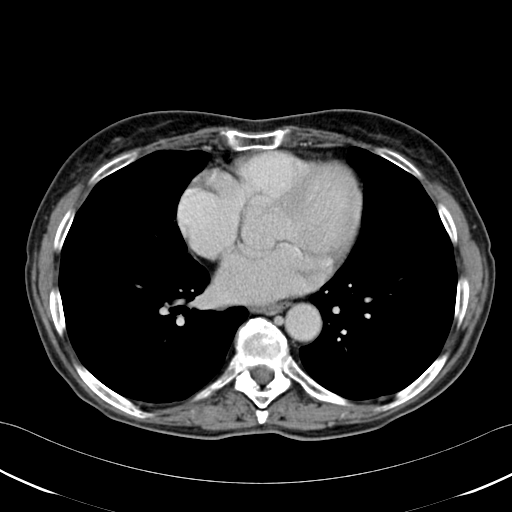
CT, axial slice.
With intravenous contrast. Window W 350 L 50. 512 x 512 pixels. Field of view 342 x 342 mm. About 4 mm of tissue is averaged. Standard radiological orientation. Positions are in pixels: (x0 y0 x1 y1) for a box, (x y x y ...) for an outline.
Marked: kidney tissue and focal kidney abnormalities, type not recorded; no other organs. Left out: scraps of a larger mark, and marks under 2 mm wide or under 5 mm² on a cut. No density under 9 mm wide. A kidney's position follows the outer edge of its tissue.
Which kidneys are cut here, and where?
This slice is about 10 cm above the level of the kidneys and shows no kidney.
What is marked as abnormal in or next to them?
None.